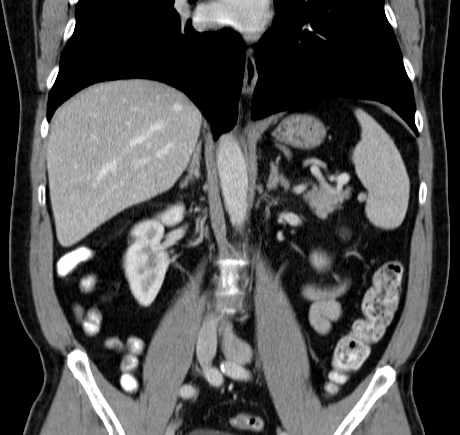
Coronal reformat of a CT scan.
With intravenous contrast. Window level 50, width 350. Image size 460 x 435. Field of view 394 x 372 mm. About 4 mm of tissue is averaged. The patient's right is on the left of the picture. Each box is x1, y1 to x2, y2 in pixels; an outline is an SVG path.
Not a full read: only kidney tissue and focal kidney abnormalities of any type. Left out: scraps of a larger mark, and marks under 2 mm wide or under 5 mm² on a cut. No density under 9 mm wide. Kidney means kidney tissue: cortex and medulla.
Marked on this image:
Right kidney tissue: x1=123 y1=202 x2=186 y2=308. The left renal parenchyma is at x1=309 y1=251 x2=331 y2=269.
The right kidney has a focal abnormality of 8 by 7 mm, lateral mid portion, at x1=128 y1=234 x2=138 y2=245.
No focal abnormality is recorded in the left kidney on this cut.